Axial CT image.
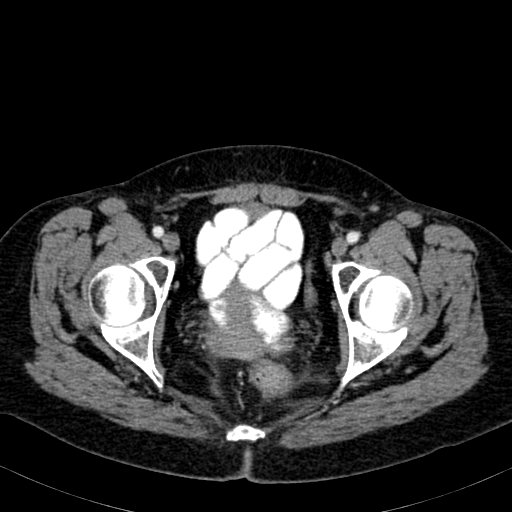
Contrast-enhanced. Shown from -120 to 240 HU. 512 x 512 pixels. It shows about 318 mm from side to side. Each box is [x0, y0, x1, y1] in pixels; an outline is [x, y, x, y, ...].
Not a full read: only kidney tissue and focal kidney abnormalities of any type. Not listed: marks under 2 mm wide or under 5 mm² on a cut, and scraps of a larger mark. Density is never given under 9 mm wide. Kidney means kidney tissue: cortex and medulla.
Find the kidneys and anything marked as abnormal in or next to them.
The slice lies below the level of the kidneys, by roughly 18 cm; no kidney tissue is cut.